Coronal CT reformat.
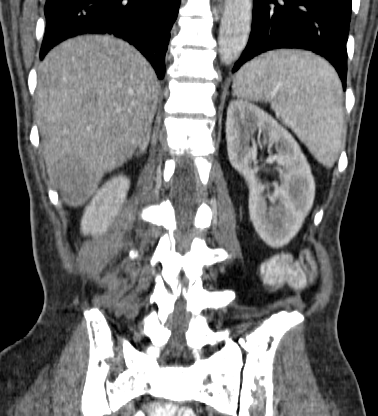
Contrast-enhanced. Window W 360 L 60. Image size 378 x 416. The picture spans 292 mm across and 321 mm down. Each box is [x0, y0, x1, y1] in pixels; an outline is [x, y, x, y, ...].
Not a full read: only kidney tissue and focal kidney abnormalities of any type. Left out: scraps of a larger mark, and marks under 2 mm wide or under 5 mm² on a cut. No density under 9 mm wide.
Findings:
The right renal parenchyma is at [79, 175, 128, 235]. Left kidney tissue: [225, 97, 317, 251].
No focal abnormality is marked in either kidney on this image.